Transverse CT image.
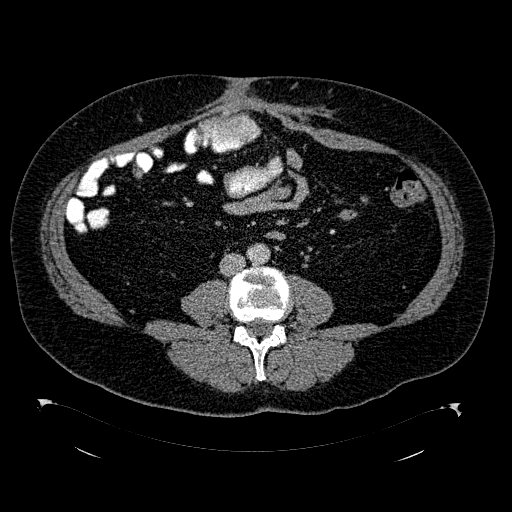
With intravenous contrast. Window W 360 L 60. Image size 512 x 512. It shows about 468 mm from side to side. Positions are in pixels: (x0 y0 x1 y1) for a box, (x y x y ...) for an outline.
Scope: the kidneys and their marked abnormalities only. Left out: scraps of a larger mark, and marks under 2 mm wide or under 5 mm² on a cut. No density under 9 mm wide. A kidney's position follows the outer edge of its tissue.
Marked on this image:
The slice lies below the level of the kidneys, by less than 3 cm; no kidney tissue is cut.